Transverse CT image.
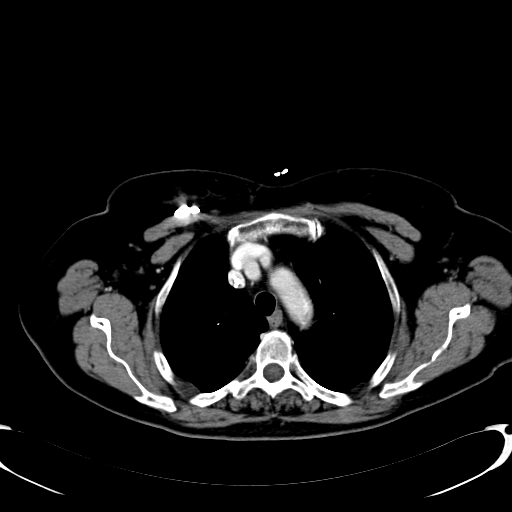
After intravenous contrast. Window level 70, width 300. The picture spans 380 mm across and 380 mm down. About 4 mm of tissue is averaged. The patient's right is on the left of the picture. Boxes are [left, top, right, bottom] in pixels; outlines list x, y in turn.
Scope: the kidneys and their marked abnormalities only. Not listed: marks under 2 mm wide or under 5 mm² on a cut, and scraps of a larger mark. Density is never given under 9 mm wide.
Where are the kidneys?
No kidney is on this slice, which lies about 20 cm above the level of the kidneys.
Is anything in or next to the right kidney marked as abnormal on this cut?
No.
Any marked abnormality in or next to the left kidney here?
No.